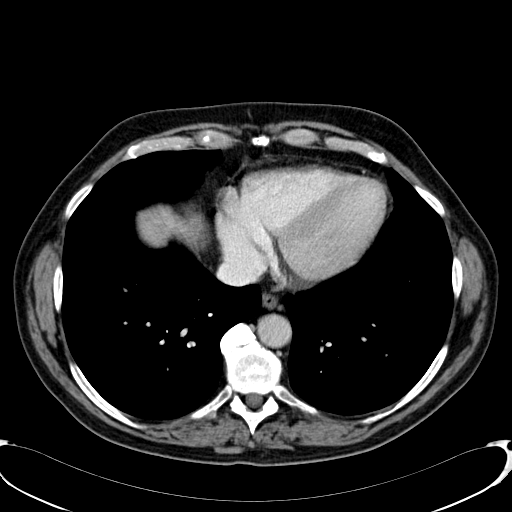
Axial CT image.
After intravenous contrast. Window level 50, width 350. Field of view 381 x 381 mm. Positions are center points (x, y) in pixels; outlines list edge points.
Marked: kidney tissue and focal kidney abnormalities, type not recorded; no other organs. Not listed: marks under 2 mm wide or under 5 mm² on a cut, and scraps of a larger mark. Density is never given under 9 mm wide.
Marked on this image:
The slice lies above the level of the kidneys, by roughly 9 cm; no kidney tissue is cut.